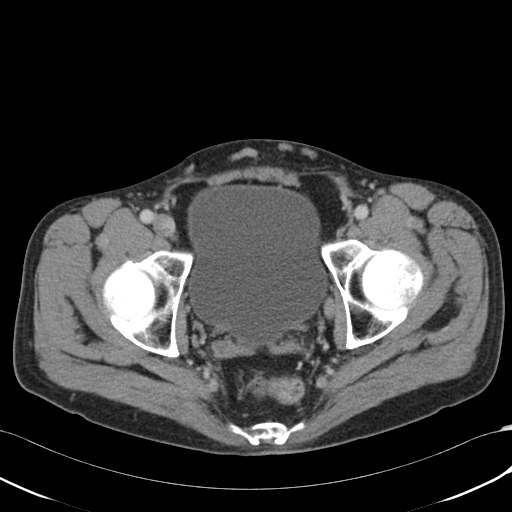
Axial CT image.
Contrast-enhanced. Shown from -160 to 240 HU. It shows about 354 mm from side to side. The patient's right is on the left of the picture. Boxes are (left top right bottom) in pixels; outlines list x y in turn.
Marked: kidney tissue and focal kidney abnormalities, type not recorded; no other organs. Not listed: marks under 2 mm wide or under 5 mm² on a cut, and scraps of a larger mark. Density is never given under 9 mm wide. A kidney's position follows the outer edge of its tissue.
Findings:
No kidney is on this slice, which lies roughly 15 cm below the level of the kidneys.